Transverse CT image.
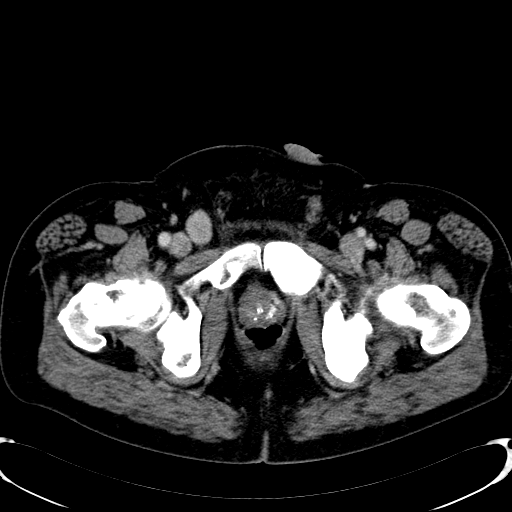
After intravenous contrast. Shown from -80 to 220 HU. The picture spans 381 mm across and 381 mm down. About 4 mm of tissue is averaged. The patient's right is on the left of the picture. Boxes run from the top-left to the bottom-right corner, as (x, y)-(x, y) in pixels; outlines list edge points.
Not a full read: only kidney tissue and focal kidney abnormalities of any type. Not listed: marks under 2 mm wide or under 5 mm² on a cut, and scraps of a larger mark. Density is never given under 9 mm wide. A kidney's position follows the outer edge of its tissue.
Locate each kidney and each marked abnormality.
The slice lies below the level of the kidneys, by roughly 20 cm; no kidney tissue is cut.